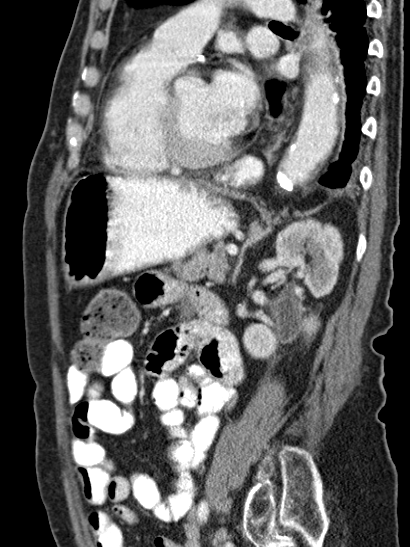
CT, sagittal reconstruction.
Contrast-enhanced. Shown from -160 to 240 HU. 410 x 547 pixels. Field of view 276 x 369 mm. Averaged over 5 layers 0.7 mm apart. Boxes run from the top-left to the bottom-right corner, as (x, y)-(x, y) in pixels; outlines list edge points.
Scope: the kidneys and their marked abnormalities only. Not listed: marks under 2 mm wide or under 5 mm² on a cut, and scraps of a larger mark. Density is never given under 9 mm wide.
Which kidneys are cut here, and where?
Left kidney tissue: in three parts, outline (257, 324) (262, 324) (265, 326) (274, 335) (273, 340) (274, 350) (269, 356) (264, 358) (259, 358) (251, 355) (247, 351) (244, 344) (244, 335) (247, 328) (252, 325), outline (301, 221) (316, 221) (323, 225) (331, 226) (338, 231) (341, 237) (342, 258) (338, 268) (337, 279) (330, 293) (321, 298) (316, 298) (312, 294) (309, 287) (304, 282) (303, 274) (295, 268) (278, 267) (274, 273) (261, 270) (261, 265) (265, 261) (272, 260) (276, 257) (276, 243) (279, 234) (290, 224) and (301, 315)-(320, 336).
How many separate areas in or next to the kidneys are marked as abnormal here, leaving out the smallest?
None.
No focal abnormality is marked in the left kidney on this image.